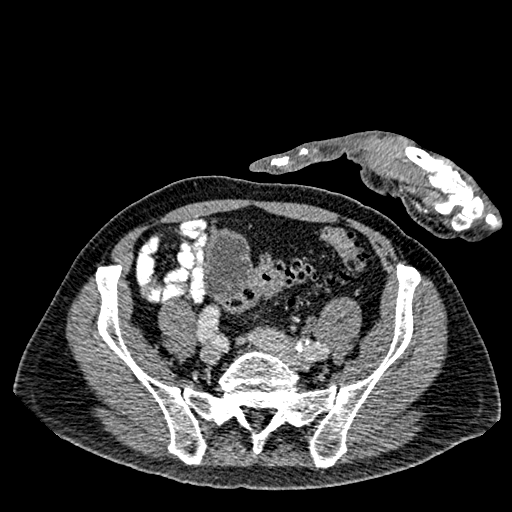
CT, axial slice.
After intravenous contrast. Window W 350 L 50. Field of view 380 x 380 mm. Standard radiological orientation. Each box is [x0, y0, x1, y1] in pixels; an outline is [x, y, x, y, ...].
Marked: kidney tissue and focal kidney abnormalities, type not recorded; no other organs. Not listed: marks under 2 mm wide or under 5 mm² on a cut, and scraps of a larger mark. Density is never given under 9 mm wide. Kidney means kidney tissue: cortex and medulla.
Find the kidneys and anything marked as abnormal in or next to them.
The slice lies below the level of the kidney, by about 6 cm; no kidney tissue is cut.